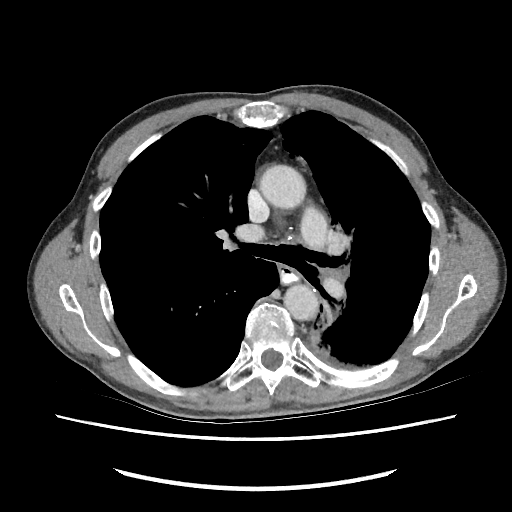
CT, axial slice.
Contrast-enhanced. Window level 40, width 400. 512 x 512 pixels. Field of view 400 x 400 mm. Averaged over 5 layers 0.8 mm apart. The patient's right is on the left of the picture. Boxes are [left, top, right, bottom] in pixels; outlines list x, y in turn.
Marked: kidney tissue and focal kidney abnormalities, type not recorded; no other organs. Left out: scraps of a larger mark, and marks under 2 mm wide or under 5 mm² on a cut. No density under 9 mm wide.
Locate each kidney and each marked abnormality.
No kidney is on this slice, which lies about 16 cm above the level of the kidneys.